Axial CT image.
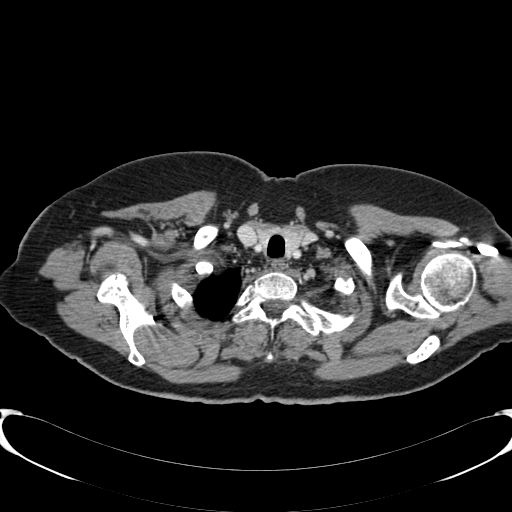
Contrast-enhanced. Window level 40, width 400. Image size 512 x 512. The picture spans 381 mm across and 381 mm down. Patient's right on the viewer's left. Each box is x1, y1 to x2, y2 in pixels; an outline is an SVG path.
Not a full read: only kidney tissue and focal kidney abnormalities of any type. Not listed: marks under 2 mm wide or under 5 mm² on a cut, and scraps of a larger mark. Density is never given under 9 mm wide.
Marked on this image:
No kidney is on this slice, which lies roughly 28 cm above the level of the kidneys.